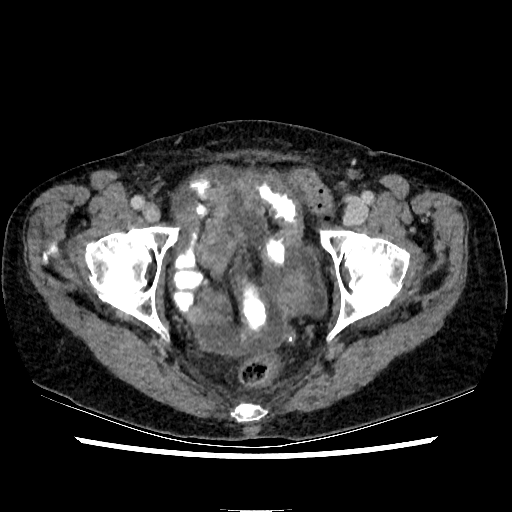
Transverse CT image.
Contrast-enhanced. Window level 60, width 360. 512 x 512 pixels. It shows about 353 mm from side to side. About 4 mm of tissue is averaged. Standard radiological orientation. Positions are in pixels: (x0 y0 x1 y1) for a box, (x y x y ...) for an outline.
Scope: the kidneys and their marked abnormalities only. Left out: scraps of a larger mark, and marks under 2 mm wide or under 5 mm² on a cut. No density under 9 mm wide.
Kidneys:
This slice is about 15 cm below the level of the kidneys and shows no kidney.